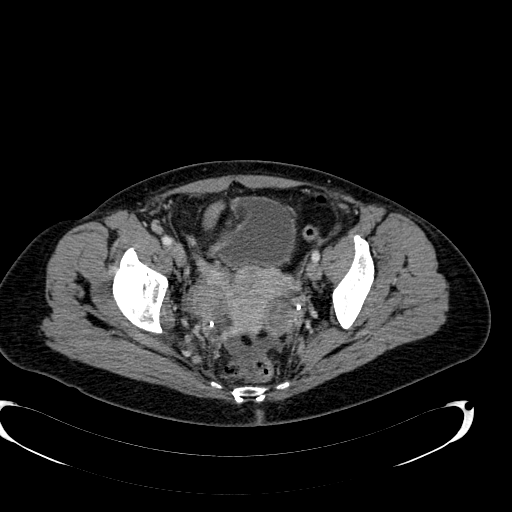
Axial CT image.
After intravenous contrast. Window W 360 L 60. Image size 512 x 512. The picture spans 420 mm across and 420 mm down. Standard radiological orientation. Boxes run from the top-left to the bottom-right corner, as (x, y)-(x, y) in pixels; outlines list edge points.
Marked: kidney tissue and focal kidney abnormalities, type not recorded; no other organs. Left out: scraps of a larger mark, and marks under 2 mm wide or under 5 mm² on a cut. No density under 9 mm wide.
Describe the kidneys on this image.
This slice is roughly 15 cm below the level of the kidneys and shows no kidney.